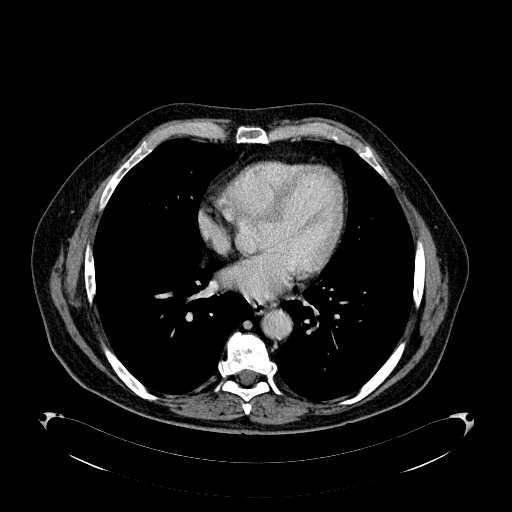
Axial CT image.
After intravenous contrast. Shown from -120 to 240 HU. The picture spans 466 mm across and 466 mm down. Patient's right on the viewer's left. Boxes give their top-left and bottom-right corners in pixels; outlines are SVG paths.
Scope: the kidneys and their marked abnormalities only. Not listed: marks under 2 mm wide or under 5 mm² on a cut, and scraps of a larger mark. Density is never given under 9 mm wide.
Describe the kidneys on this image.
This slice is roughly 14 cm above the level of the kidneys and shows no kidney.